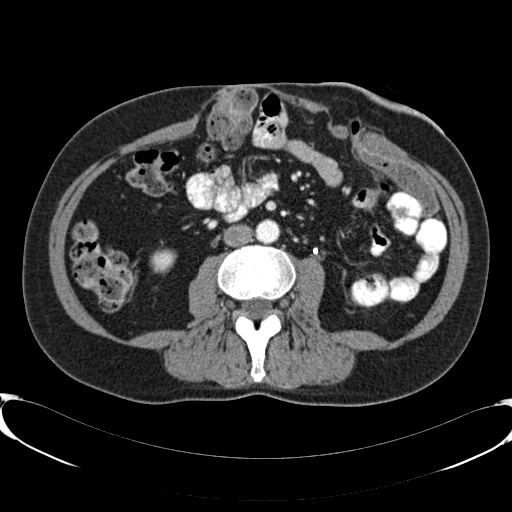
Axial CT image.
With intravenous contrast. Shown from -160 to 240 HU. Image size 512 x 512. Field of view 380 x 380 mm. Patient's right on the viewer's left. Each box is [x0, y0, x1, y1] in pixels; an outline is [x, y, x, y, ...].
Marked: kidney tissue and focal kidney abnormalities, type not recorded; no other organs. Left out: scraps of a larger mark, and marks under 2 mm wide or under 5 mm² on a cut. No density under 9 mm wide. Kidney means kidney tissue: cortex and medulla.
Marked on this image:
Right kidney [152, 249, 177, 273], at the level of its lower third. The left kidney is not seen on this cut.
No focal abnormality is marked in the right kidney on this image.